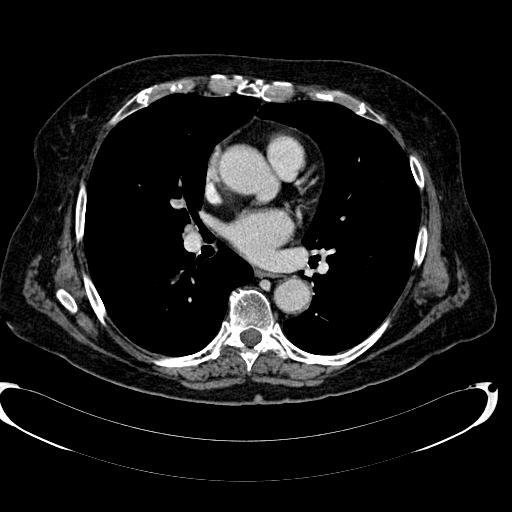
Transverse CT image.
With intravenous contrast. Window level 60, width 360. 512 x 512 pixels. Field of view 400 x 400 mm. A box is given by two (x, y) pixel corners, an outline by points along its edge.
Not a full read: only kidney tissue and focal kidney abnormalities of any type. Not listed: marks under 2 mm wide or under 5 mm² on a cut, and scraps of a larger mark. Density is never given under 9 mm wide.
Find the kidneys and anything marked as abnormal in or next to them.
No kidney is on this slice, which lies roughly 14 cm above the level of the kidneys.